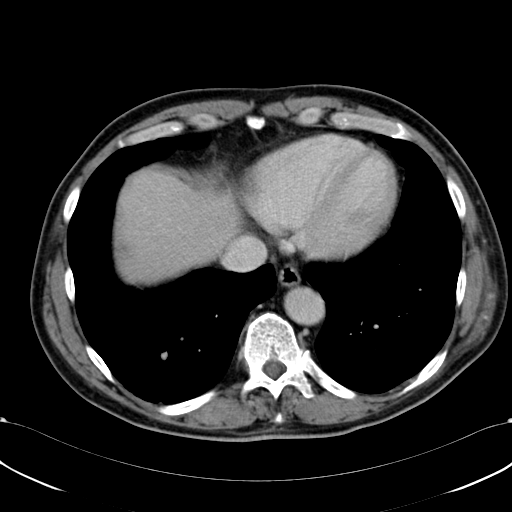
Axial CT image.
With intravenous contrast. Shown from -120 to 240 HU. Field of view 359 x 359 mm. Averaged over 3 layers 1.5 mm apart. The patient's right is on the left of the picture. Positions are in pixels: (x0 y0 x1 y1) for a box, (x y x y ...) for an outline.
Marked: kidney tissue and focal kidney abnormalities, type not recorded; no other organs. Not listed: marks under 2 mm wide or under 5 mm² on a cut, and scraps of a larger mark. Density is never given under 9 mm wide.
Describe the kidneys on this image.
No kidney is on this slice, which lies roughly 8 cm above the level of the kidneys.